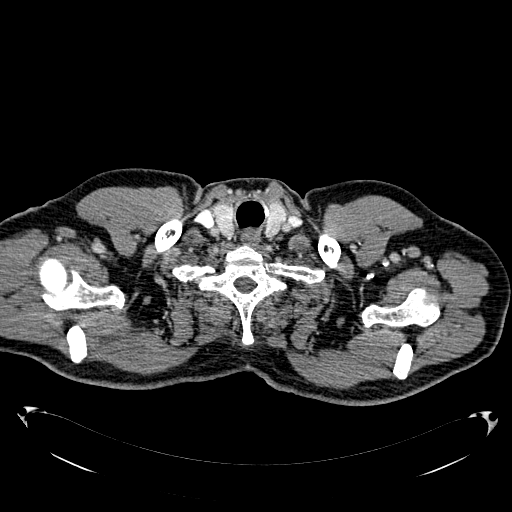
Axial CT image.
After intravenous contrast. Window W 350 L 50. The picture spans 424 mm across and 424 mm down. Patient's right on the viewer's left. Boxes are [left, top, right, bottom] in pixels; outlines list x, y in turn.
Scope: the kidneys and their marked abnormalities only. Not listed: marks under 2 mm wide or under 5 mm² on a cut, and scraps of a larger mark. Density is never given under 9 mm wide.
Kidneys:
The slice lies above the level of the kidney, by about 28 cm; no kidney tissue is cut.